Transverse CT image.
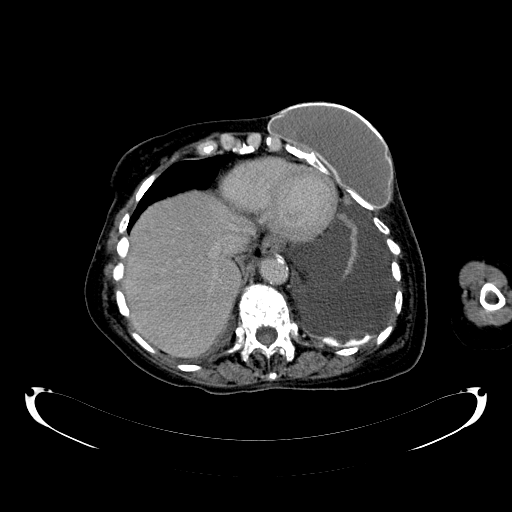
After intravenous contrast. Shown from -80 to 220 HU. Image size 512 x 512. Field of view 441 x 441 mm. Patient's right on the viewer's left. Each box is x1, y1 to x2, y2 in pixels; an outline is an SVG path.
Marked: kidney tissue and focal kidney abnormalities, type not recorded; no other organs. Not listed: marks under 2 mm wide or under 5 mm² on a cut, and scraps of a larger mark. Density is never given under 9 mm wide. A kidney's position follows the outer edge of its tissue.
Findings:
This slice is less than 3 cm above the level of the kidneys and shows no kidney.